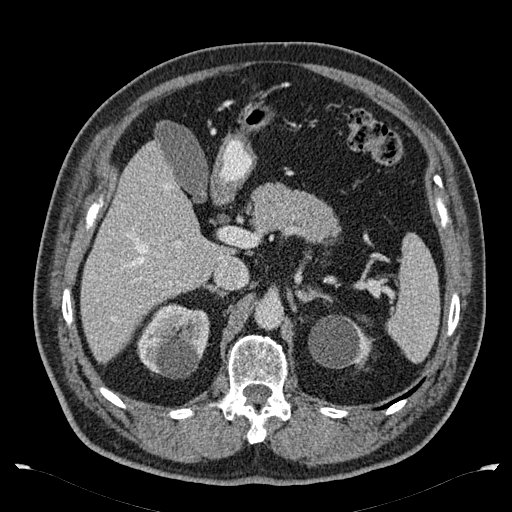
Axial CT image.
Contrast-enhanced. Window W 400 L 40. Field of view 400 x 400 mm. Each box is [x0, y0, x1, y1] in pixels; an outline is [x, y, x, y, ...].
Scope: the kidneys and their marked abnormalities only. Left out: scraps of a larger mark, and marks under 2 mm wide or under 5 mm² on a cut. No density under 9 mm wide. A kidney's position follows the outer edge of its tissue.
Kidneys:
Right kidney tissue: outline [167, 305, 180, 306, 187, 310, 204, 312, 208, 319, 209, 335, 204, 352, 200, 358, 196, 354, 195, 349, 186, 342, 177, 341, 174, 344, 165, 344, 161, 348, 157, 356, 157, 367, 161, 374, 160, 375, 151, 370, 141, 359, 139, 342, 146, 325, 154, 314, 159, 309]; the slice crosses its upper third. Left kidney tissue: outline [349, 319, 358, 322, 361, 325, 370, 339, 372, 346, 369, 354, 358, 365, 352, 365, 352, 363, 358, 356, 361, 346, 361, 341, 358, 332], cut through its upper third.
The right kidney has a focal lesion of 33 x 31 mm, posterior part, outline [176, 341, 187, 342, 195, 348, 198, 356, 198, 366, 196, 370, 187, 378, 172, 380, 164, 377, 159, 372, 157, 368, 157, 355, 164, 344, 173, 344]; average density 5 HU, near water density. The left kidney has a focal lesion of 43 x 39 mm, medial part, outline [329, 315, 344, 316, 349, 320, 358, 331, 361, 340, 361, 347, 357, 359, 352, 364, 341, 368, 330, 368, 323, 365, 314, 357, 309, 348, 309, 334, 312, 327, 322, 317]; about 0 HU inside, close to water in density, lower than the kidney tissue beside it (about 85 HU).